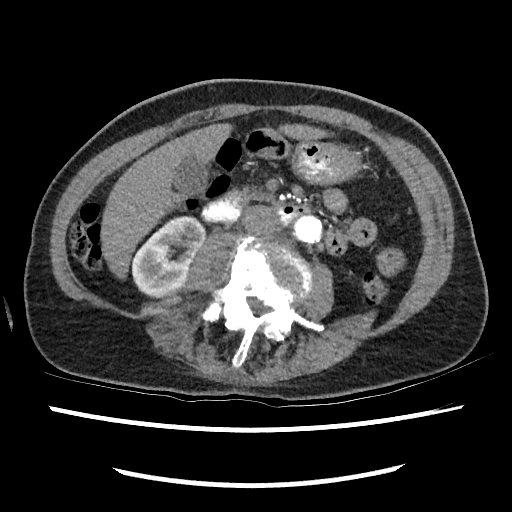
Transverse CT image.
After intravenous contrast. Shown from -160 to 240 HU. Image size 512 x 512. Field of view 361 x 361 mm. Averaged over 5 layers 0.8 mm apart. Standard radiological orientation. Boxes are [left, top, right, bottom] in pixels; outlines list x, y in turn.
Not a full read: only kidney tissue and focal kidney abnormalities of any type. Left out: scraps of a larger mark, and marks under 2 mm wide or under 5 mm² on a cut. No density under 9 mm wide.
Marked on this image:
Right kidney tissue: outline [182, 216, 190, 216, 200, 222, 205, 232, 204, 242, 198, 248, 194, 257, 189, 262, 187, 267, 186, 280, 182, 286, 171, 293, 163, 296, 147, 295, 134, 282, 133, 258, 142, 246, 167, 222]. The left kidney ends at about this level.
No focal abnormality is recorded in the right kidney on this cut.